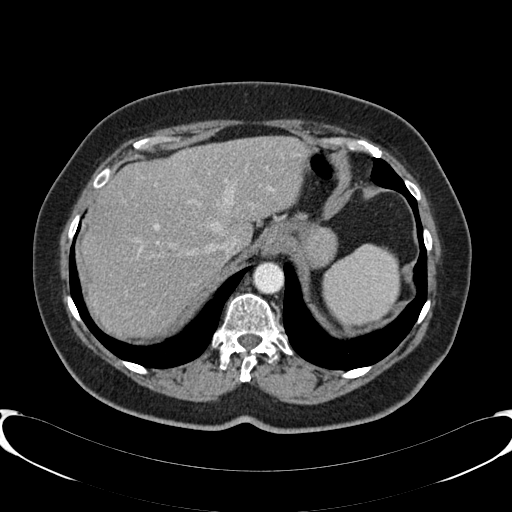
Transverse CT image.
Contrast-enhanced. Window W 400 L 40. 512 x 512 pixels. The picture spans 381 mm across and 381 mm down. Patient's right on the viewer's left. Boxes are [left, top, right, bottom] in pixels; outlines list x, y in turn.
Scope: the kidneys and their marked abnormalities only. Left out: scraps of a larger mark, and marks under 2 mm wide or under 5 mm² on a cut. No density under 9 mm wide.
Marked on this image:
This slice is roughly 4 cm above the level of the kidneys and shows no kidney.